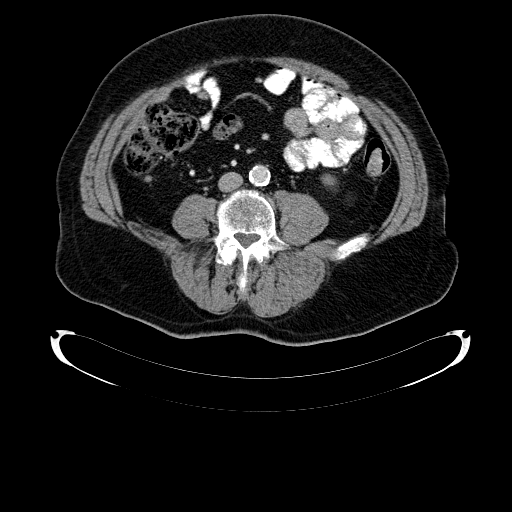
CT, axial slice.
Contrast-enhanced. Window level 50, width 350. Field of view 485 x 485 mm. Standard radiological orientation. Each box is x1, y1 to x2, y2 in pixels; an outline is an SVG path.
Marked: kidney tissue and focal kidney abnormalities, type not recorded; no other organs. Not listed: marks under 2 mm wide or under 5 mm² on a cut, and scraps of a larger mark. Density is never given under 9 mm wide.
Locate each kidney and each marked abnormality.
No right kidney on this image. Left kidney tissue: x1=319 y1=172 x2=339 y2=192, at the level of its lower pole.